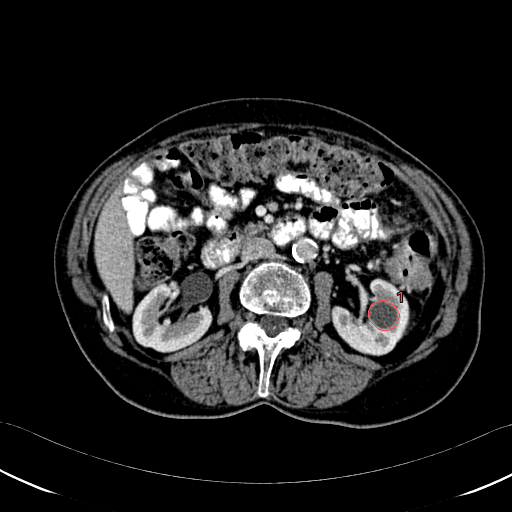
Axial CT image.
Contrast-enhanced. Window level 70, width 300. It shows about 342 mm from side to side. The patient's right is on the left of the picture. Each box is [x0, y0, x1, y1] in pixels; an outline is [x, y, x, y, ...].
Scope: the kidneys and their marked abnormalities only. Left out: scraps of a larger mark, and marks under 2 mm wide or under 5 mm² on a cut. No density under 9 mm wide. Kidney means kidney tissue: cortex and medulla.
Right kidney tissue: outline [160, 284, 165, 284, 166, 286, 168, 286, 169, 289, 168, 296, 166, 297, 165, 301, 160, 306, 159, 309, 159, 321, 161, 323, 176, 323, 178, 320, 185, 319, 189, 314, 195, 313, 201, 308, 207, 308, 208, 310, 210, 310, 211, 313, 211, 323, 205, 334, 195, 343, 190, 344, 189, 346, 184, 347, 183, 349, 175, 350, 174, 352, 160, 352, 156, 351, 156, 349, 151, 349, 150, 347, 142, 346, 140, 343, 136, 341, 133, 334, 132, 320, 136, 308, 141, 303, 142, 299, 154, 287, 159, 286], cut through its middle third. Left kidney tissue: outline [377, 278, 380, 278, 381, 280, 388, 281, 393, 286, 397, 287, 409, 302, 410, 310, 409, 326, 407, 327, 403, 337, 397, 342, 394, 349, 391, 352, 380, 356, 363, 354, 358, 350, 353, 349, 340, 337, 337, 330, 335, 329, 334, 323, 332, 322, 332, 310, 334, 309, 334, 307, 340, 305, 341, 307, 346, 308, 348, 311, 350, 311, 353, 319, 356, 322, 364, 323, 367, 321, 370, 317, 371, 320, 380, 328, 388, 329, 392, 327, 398, 316, 398, 314, 395, 309, 386, 302, 378, 303, 371, 307, 371, 302, 373, 301, 374, 297, 374, 294, 371, 292, 371, 283], cut through its middle third.
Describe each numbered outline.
1. The left kidney has a focal lesion of 19 x 17 mm, about 20 HU inside, close to water in density.